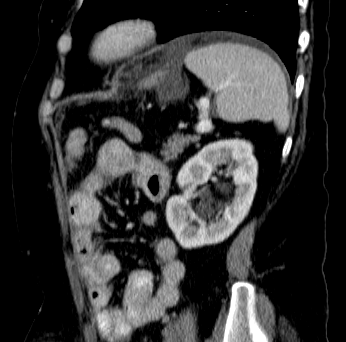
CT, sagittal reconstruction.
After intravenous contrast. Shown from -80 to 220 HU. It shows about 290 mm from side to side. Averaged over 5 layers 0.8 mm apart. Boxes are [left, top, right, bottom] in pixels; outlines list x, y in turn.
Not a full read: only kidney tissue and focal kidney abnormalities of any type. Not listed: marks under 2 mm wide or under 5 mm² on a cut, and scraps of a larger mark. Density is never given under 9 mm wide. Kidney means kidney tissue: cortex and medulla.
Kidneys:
Left kidney [164, 136, 260, 251].
[{"finding": "area marked in the renal sinus", "kidney": "left", "density": "average density 5 HU, darker than the nearby kidney tissue (about 90 HU)", "notes": "like every area marked in the sinus, possibly part of the collecting system rather than a lesion", "location": "outline [202, 190, 214, 190, 211, 195, 211, 196, 213, 198, 218, 199, 221, 201, 218, 204, 220, 206, 222, 206, 223, 205, 222, 203, 229, 203, 229, 205, 222, 209, 215, 210, 214, 210, 216, 212, 216, 216, 214, 218, 211, 219, 198, 218, 200, 215, 196, 209, 196, 204, 197, 202, 200, 201, 198, 200, 201, 196, 199, 195, 197, 195]"},
{"finding": "area marked in the renal sinus", "kidney": "left", "density": "about 5 HU inside, near water density, darker than the nearby kidney tissue (about 95 HU)", "location": "[214, 181, 233, 193]"}]